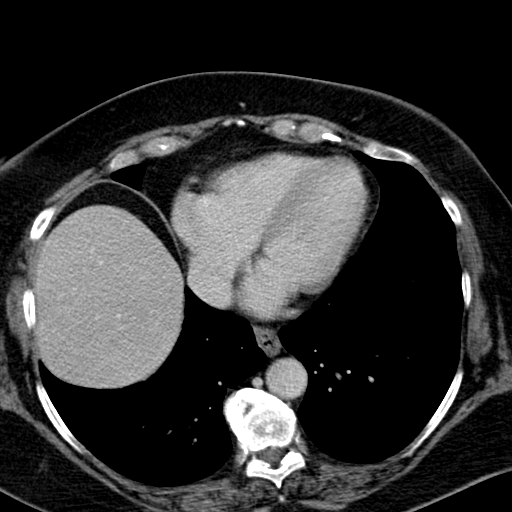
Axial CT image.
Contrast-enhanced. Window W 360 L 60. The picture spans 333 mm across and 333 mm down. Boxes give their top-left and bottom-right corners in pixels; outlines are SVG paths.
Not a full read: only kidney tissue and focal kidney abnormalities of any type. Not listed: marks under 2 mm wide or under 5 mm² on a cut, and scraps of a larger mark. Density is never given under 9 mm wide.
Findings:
This slice is about 7 cm above the level of the kidneys and shows no kidney.